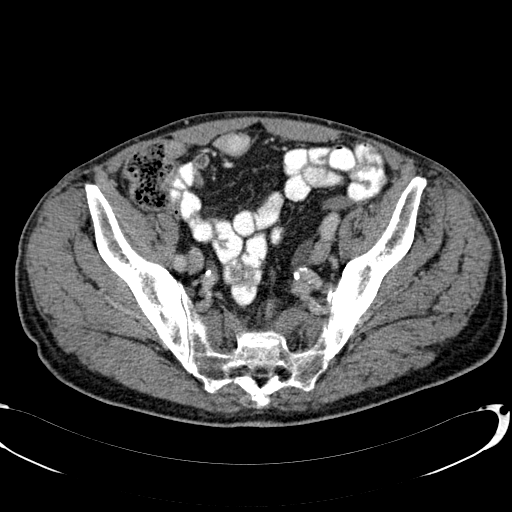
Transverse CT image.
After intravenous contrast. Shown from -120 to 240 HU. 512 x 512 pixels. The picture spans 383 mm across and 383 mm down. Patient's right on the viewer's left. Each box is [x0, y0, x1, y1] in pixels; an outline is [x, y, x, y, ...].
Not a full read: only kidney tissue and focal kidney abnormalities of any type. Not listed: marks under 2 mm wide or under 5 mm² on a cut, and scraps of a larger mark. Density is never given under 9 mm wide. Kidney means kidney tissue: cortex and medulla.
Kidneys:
No kidney is on this slice, which lies roughly 4 cm below the level of the kidneys.